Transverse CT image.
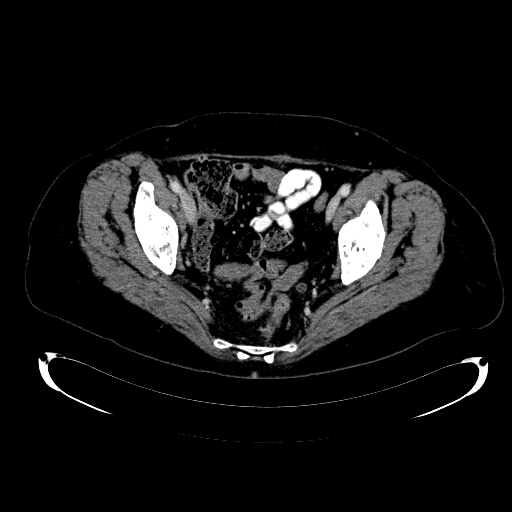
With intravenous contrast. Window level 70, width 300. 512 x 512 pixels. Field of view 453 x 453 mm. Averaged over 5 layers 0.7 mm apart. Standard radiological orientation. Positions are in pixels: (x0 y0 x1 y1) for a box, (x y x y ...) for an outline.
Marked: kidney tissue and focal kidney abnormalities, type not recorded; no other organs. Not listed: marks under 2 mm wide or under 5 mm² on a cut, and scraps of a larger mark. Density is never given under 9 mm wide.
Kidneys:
This slice is about 12 cm below the level of the kidneys and shows no kidney.